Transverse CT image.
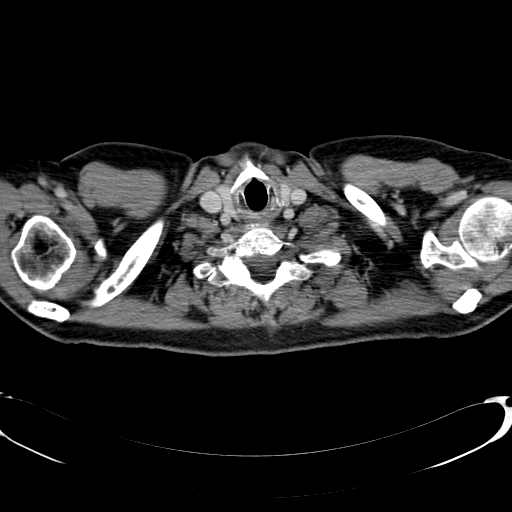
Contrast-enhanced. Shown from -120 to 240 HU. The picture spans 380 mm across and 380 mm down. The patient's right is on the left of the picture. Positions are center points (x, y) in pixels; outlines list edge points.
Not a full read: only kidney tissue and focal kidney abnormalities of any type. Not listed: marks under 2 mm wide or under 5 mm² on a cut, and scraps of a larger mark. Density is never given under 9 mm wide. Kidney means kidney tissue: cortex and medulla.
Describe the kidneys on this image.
No kidney is on this slice, which lies roughly 25 cm above the level of the kidneys.